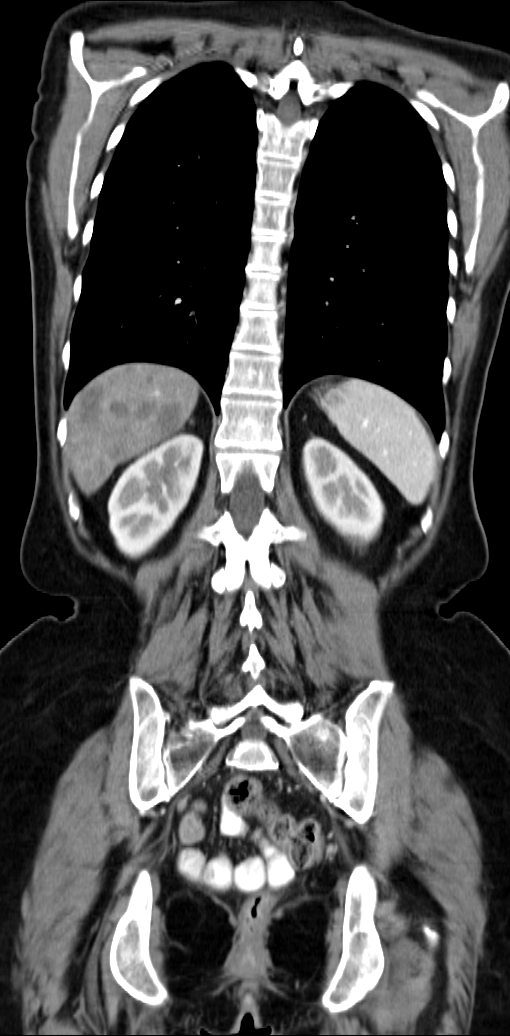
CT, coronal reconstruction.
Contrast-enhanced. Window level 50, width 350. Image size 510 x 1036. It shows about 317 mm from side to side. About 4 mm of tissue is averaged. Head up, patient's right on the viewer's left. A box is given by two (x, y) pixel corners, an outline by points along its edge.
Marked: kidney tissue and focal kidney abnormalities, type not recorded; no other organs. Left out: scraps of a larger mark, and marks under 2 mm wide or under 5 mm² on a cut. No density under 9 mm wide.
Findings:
The right renal parenchyma is at (106, 433)-(205, 558). The left renal parenchyma is at (302, 435)-(385, 542).
| Finding and side | Description | Size on this cut | Attenuation | Position |
|---|---|---|---|---|
| lesion, left kidney | seen only at its margin on this cut | - | - | (345, 533)-(367, 549) |
No focal abnormality is marked in the right kidney on this image.